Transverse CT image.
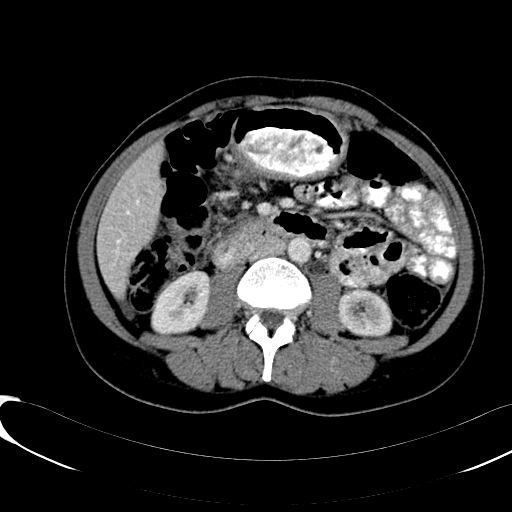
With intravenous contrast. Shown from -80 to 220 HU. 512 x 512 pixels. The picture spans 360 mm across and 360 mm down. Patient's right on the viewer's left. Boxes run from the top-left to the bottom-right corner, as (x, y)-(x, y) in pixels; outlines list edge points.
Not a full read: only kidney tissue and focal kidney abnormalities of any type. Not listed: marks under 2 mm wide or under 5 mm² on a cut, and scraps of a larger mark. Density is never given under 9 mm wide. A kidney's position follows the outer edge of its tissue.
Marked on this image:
The right renal parenchyma is at (150, 268)-(212, 335); the slice crosses its lower third. Left kidney tissue: (338, 288)-(395, 339); the slice crosses its lower third.
Abnormality of the left kidney, anteromedial part, 7 mm, at (343, 287)-(354, 295).
The right kidney shows no marked abnormality here.